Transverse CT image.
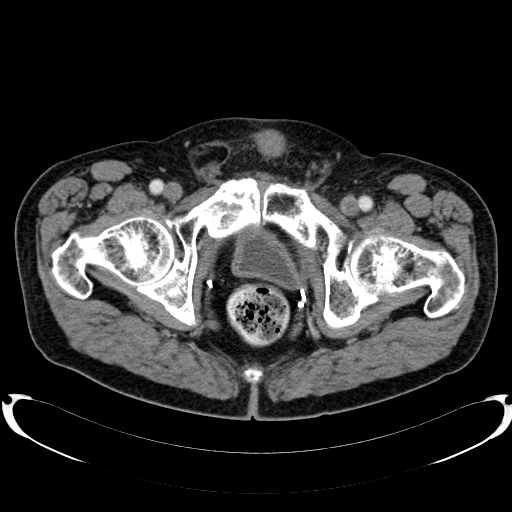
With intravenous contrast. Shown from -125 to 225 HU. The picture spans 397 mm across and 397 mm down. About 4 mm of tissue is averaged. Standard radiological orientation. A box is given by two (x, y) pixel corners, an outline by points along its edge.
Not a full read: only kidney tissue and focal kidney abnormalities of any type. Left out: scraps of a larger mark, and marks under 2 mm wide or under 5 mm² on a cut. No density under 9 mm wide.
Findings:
This slice is roughly 18 cm below the level of the kidneys and shows no kidney.